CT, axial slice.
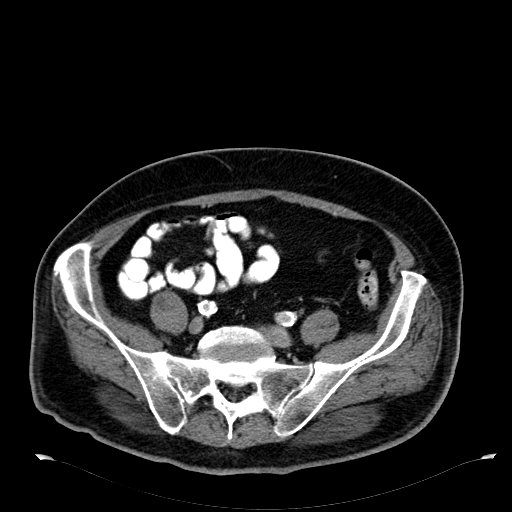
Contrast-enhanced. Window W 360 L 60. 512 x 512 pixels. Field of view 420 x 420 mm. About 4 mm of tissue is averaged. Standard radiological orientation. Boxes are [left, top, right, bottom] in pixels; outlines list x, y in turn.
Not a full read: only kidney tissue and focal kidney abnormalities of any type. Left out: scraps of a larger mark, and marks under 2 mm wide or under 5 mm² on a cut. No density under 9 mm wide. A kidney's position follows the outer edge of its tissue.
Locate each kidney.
The slice lies below the level of the kidneys, by roughly 10 cm; no kidney tissue is cut.
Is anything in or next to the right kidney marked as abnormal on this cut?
No.
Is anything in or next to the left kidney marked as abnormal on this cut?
No.